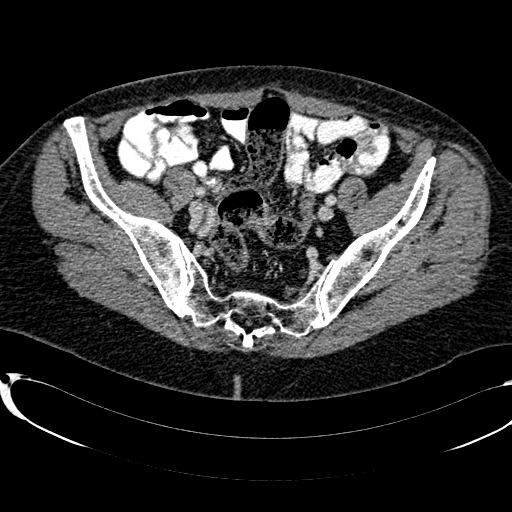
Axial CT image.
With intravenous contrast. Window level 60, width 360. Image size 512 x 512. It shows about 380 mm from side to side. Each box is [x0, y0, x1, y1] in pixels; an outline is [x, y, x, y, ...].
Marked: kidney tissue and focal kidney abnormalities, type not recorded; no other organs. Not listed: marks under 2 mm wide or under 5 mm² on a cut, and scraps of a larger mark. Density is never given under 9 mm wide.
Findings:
No kidney is on this slice, which lies about 6 cm below the level of the kidneys.